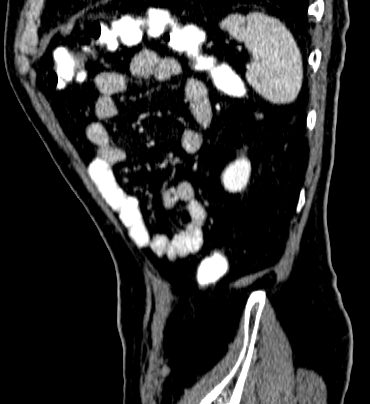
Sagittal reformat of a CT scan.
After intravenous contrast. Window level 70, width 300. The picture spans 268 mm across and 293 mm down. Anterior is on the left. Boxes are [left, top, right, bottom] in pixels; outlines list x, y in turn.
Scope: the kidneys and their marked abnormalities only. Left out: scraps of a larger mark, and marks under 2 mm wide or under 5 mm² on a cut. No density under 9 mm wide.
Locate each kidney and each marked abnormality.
The left renal parenchyma is at [221, 157, 253, 192].
No focal lesion is recorded in the left kidney on this cut.